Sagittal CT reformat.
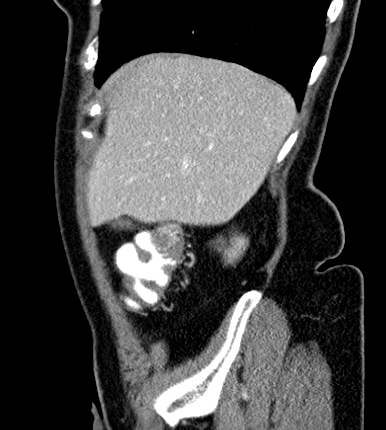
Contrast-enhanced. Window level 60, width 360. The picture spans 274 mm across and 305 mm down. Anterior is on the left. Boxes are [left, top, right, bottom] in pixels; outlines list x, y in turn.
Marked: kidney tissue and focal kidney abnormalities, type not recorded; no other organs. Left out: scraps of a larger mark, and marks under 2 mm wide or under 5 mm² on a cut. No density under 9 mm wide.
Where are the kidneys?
The right renal parenchyma is at [222, 236, 249, 264].
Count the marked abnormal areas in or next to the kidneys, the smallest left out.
None.
The right kidney shows no marked focal abnormality here.